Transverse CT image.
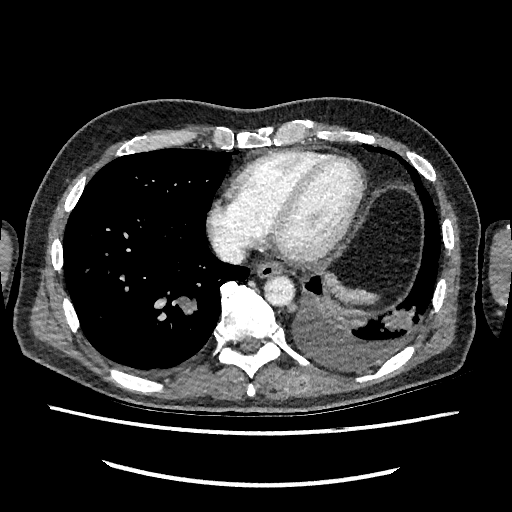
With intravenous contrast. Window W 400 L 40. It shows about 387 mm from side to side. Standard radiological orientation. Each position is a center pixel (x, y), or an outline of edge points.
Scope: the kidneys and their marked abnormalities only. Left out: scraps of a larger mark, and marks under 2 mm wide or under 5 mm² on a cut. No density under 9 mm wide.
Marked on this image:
This slice is roughly 8 cm above the level of the kidney and shows no kidney.